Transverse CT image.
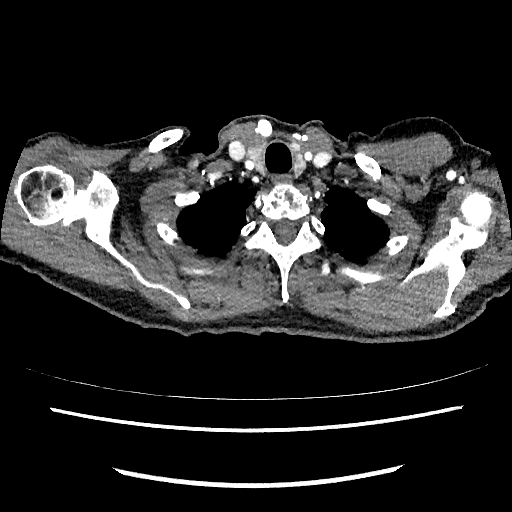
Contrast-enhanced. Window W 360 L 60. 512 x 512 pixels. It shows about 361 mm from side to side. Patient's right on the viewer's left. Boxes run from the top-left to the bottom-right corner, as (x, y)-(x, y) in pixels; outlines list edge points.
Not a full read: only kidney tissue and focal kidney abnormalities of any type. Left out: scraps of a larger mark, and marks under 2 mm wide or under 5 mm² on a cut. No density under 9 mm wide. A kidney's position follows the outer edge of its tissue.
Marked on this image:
No kidney is on this slice, which lies roughly 22 cm above the level of the kidneys.